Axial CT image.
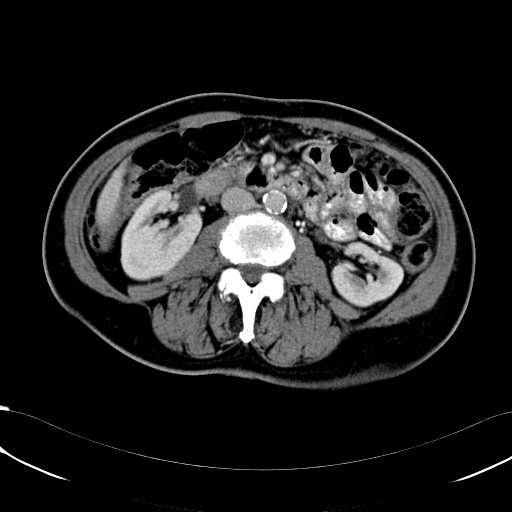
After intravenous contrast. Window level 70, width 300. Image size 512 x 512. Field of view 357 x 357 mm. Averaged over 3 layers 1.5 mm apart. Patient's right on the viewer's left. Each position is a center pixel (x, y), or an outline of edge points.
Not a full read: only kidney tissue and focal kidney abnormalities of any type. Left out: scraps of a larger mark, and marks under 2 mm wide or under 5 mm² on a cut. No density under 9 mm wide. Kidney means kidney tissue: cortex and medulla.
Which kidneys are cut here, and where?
Right kidney tissue: outline (161, 189) (171, 192) (171, 199) (169, 200) (169, 208) (168, 211) (160, 212) (153, 218) (153, 225) (159, 228) (170, 229) (178, 223) (179, 218) (183, 218) (185, 215) (196, 212) (202, 218) (202, 227) (199, 230) (194, 242) (192, 243) (191, 248) (185, 253) (184, 257) (177, 262) (171, 270) (167, 271) (165, 274) (160, 275) (159, 277) (149, 278) (148, 280) (138, 280) (137, 278) (129, 277) (123, 270) (121, 262) (123, 232) (128, 226) (129, 221) (131, 220) (136, 209) (142, 203) (143, 199) (152, 192) (160, 191); the slice crosses its interpolar region. Left kidney tissue: outline (353, 242) (363, 242) (364, 244) (369, 245) (375, 251) (379, 252) (381, 255) (390, 258) (391, 260) (397, 262) (401, 266) (403, 270) (403, 280) (399, 288) (386, 300) (378, 301) (377, 303) (368, 305) (367, 307) (359, 307) (358, 305) (349, 303) (345, 298) (341, 297) (338, 293) (336, 286) (334, 285) (333, 276) (331, 275) (333, 268) (337, 264) (348, 265) (354, 270) (354, 273) (362, 280) (366, 280) (367, 275) (370, 275) (374, 280) (375, 280) (377, 277) (377, 271) (379, 270) (379, 268) (376, 265) (373, 265) (364, 258) (357, 257) (357, 255) (356, 257) (350, 257) (346, 255) (347, 244), at the level of its interpolar region.
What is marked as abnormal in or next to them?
No focal abnormality is recorded in either kidney on this cut.